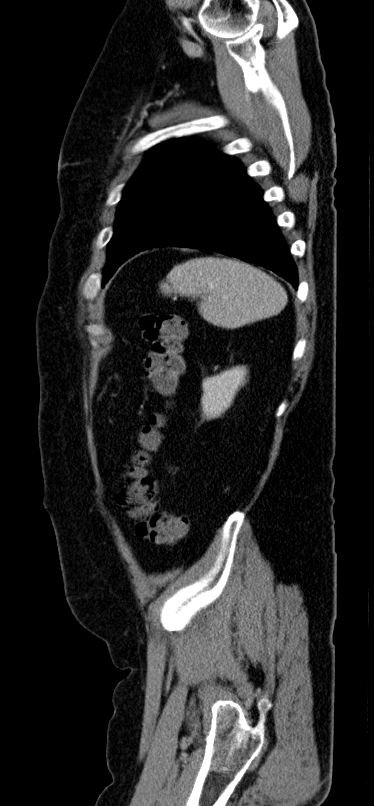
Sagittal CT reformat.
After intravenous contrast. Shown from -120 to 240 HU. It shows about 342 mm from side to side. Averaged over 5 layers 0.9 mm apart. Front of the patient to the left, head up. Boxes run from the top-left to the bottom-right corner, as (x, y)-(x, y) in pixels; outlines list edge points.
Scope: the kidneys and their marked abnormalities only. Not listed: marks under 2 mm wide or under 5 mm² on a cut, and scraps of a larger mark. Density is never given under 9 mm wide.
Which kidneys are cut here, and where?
Left kidney tissue: (199, 364)-(250, 421).
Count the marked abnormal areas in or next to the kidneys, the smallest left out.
None.
No focal abnormality is recorded in the left kidney on this cut.